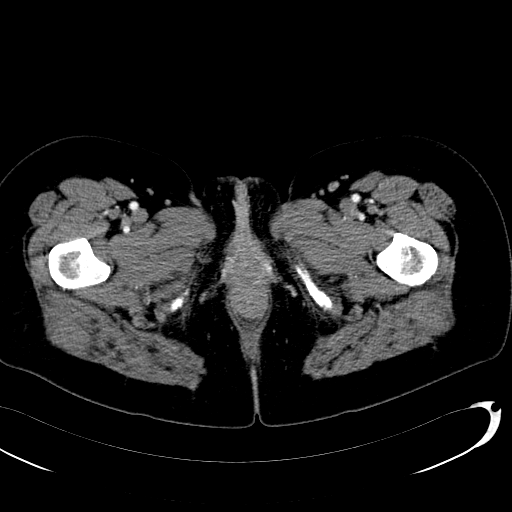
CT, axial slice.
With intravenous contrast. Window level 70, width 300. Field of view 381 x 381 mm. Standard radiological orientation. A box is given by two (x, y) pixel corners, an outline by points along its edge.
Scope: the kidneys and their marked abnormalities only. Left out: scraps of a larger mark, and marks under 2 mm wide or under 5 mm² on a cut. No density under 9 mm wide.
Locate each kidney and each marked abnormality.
No kidney is on this slice, which lies roughly 21 cm below the level of the kidneys.